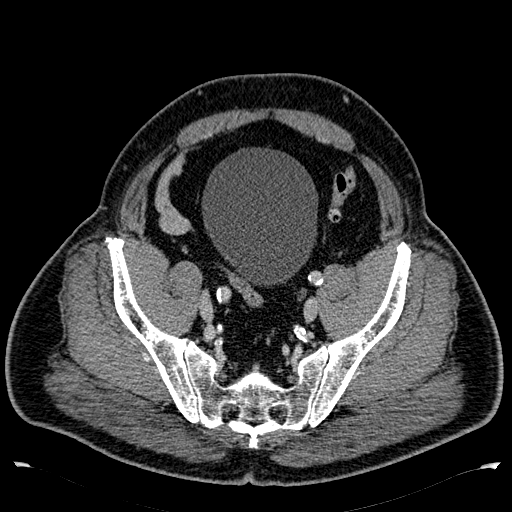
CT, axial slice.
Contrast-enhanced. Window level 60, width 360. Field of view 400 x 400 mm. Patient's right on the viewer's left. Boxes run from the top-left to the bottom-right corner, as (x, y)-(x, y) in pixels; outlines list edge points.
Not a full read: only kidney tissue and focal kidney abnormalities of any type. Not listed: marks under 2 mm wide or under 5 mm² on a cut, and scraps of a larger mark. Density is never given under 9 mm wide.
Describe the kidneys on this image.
No kidney is on this slice, which lies about 11 cm below the level of the kidneys.